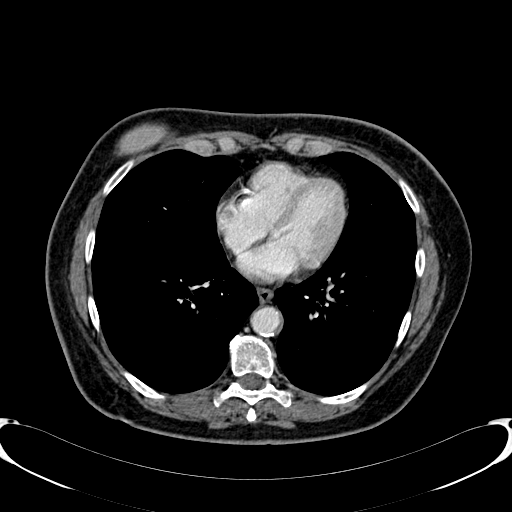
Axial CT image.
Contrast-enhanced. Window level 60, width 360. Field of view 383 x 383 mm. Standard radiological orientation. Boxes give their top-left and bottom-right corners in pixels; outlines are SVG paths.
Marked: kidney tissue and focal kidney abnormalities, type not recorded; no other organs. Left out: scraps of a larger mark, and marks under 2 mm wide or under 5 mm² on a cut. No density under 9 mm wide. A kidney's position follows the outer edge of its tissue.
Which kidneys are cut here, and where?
This slice is roughly 9 cm above the level of the kidneys and shows no kidney.
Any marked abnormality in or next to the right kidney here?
No.
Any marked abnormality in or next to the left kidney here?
No.